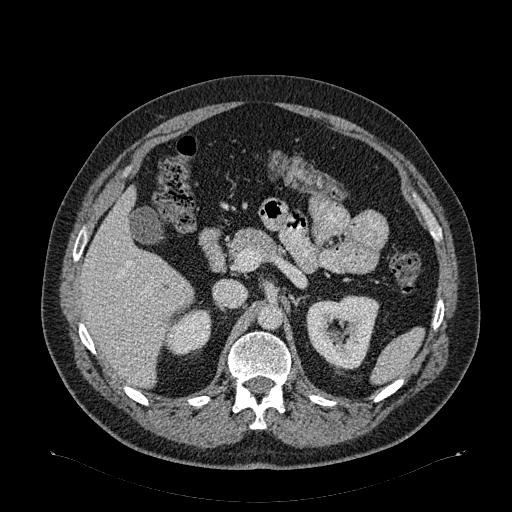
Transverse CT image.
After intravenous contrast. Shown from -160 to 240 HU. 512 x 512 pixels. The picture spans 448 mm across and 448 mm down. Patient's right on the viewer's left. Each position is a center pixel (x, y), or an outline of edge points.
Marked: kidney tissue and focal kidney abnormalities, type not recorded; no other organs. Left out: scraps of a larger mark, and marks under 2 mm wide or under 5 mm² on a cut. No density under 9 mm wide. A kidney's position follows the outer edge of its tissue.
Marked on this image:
Right kidney tissue: outline (200, 311) (207, 312) (210, 319) (210, 334) (207, 342) (202, 346) (198, 347) (197, 349) (187, 349) (183, 352) (174, 352) (170, 350) (169, 339) (170, 335) (173, 333) (175, 326) (187, 315); the slice crosses its upper pole. Left kidney tissue: outline (346, 298) (363, 298) (371, 300) (376, 304) (376, 316) (369, 337) (368, 346) (363, 361) (356, 368) (341, 368) (327, 361) (312, 344) (307, 325) (308, 312) (314, 305) (321, 302) (338, 303).
No abnormality is recorded in either kidney on this cut.